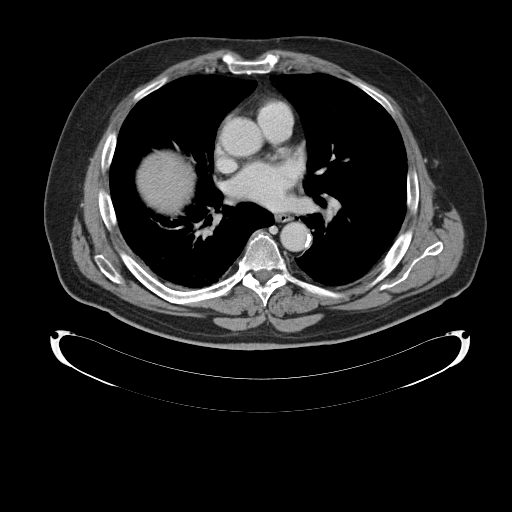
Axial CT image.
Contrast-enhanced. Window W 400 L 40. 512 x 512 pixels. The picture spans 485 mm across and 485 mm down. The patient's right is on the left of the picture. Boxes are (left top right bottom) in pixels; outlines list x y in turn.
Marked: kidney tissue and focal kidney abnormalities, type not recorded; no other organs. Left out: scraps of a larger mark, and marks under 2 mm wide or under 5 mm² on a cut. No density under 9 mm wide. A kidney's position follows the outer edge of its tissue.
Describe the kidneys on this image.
The slice lies above the level of the kidneys, by roughly 13 cm; no kidney tissue is cut.